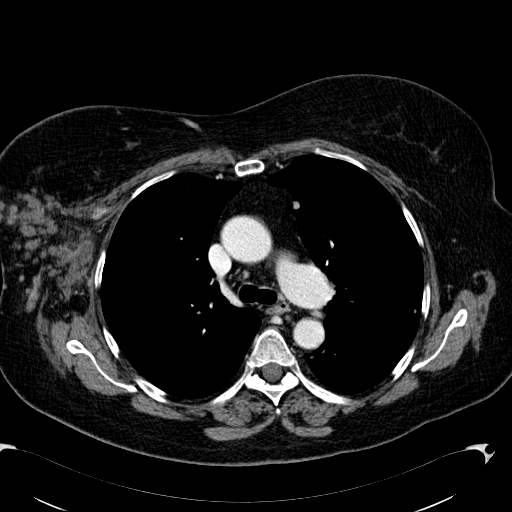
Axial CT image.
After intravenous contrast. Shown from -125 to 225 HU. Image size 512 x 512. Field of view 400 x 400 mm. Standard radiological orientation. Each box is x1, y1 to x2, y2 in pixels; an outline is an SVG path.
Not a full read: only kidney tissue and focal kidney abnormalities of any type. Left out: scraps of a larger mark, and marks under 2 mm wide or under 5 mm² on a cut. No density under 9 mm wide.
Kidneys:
The slice lies above the level of the kidneys, by about 15 cm; no kidney tissue is cut.